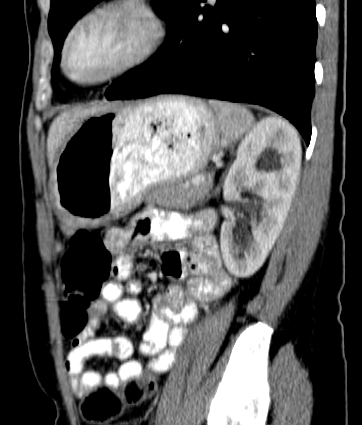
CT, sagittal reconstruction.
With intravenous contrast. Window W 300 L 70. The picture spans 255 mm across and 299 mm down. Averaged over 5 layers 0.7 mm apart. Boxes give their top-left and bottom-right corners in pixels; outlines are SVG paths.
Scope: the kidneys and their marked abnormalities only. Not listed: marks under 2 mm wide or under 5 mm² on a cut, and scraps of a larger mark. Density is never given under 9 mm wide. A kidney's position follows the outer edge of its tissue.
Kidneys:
Left kidney tissue: outline M266 116H275L285 120L296 130L302 149L298 183L288 217L278 238L270 249V252L266 260L251 277H235L226 268L224 258L221 252V225L227 219L231 218L234 221V236L236 242L239 245L245 246L252 237V232L258 222L262 211L263 203L265 201L261 196H255L251 192H243L239 200L235 202H228L224 193L225 179L234 163L241 142L253 130L259 119Z.
No abnormality is recorded in the left kidney on this cut.